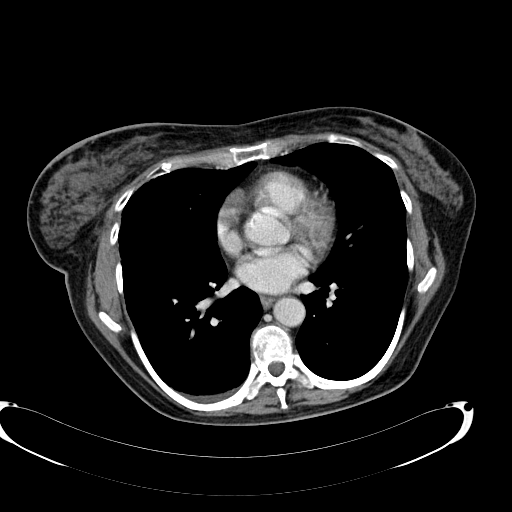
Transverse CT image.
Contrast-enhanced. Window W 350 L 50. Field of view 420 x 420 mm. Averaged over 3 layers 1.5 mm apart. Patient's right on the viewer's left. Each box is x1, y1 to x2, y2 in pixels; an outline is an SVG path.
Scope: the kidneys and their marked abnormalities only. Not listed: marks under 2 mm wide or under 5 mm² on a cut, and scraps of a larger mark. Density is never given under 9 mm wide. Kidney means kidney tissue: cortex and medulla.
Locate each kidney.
This slice is about 11 cm above the level of the kidneys and shows no kidney.
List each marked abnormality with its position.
None.